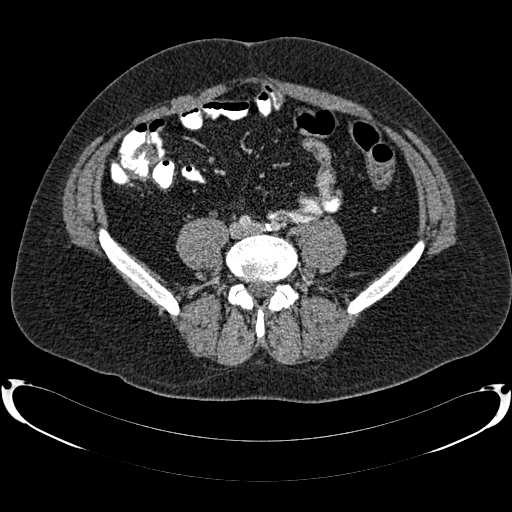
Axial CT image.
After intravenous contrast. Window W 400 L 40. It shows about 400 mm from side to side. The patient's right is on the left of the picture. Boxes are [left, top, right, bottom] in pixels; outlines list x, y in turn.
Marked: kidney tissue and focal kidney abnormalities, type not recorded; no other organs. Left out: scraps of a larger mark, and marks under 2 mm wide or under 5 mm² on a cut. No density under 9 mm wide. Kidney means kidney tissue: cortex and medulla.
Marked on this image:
This slice is roughly 5 cm below the level of the kidneys and shows no kidney.